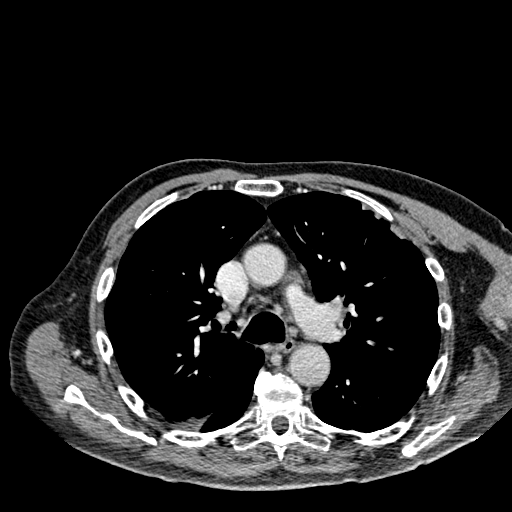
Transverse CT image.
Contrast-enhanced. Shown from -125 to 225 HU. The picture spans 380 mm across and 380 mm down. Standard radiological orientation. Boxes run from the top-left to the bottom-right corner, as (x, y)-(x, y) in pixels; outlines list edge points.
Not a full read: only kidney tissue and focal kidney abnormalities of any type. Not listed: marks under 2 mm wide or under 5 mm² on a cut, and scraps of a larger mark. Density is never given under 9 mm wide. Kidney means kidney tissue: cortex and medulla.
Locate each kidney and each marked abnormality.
The slice lies above the level of the kidney, by roughly 18 cm; no kidney tissue is cut.